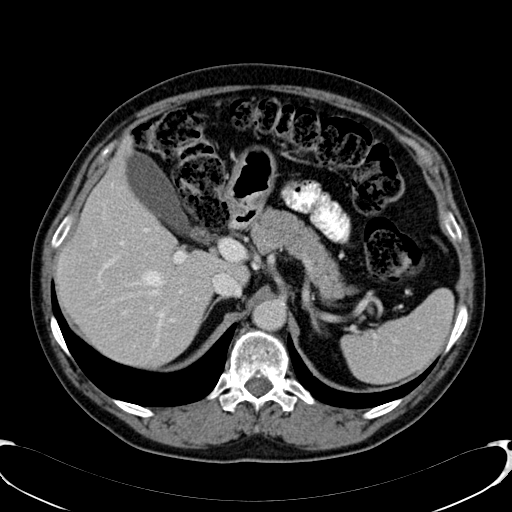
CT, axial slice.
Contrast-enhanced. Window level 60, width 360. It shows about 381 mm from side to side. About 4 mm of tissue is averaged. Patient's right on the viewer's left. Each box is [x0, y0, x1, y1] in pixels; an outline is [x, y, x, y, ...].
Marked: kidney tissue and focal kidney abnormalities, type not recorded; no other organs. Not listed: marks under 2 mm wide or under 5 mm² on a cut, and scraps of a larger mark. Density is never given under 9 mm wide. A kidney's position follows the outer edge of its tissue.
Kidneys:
No kidney is on this slice, which lies less than 3 cm above the level of the kidneys.